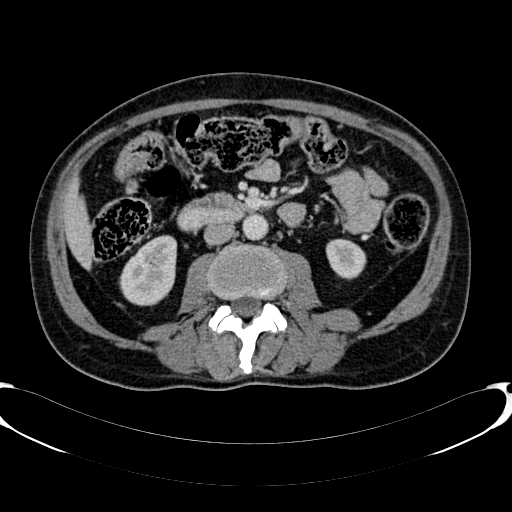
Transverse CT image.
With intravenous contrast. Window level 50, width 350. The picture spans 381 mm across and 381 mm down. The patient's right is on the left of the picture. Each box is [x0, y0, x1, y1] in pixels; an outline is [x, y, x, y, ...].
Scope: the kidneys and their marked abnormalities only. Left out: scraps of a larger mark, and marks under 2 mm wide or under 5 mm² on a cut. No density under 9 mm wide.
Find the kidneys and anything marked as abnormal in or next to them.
Right kidney [118, 233, 179, 307]; the slice crosses its lower pole. Left kidney tissue: [325, 237, 369, 282], at the level of its lower pole.
No lesion is recorded in either kidney on this cut.